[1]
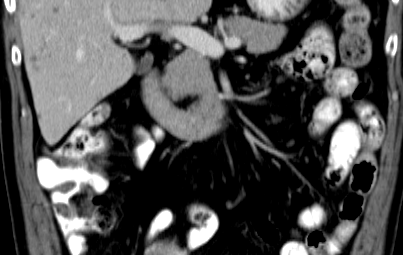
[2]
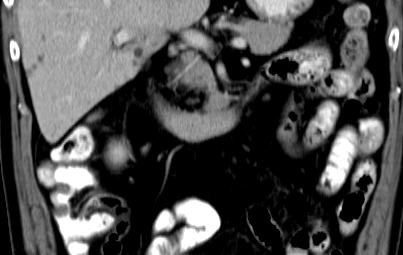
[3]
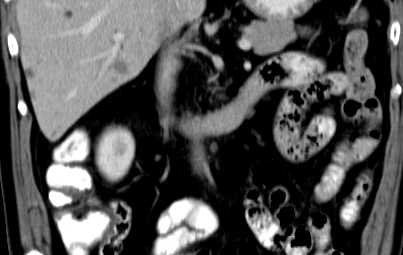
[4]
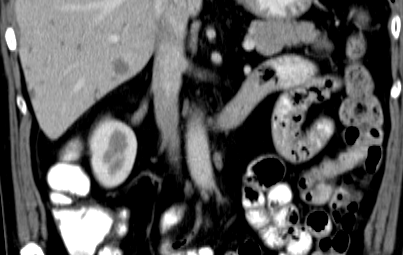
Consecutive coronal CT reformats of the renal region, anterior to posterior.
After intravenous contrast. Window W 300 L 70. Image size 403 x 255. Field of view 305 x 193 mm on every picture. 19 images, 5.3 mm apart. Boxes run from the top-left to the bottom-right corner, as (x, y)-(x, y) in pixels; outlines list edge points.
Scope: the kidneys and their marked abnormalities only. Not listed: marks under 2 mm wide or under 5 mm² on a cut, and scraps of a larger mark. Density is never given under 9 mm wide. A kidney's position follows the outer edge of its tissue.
Right kidney: first seen on image 2. Images 1 to 4: no abnormality recorded.
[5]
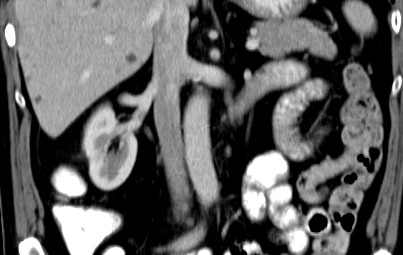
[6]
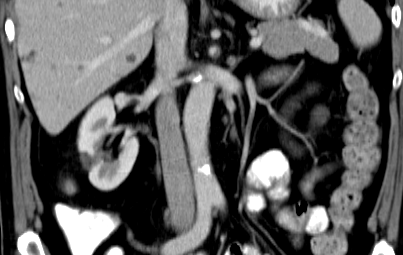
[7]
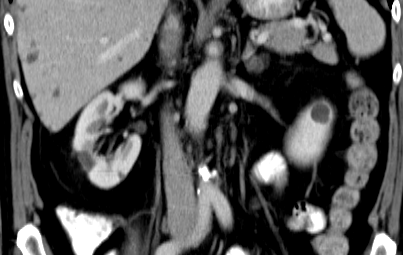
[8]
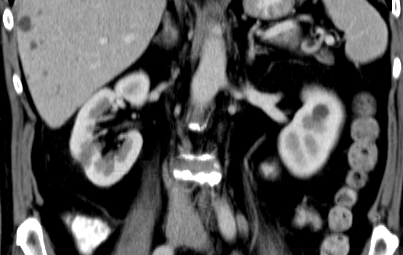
The left kidney comes into view on image 7. Image 7: left kidney outline (326, 103) (331, 106) (334, 115) (328, 138) (318, 157) (313, 162) (300, 166) (293, 162) (289, 157) (287, 150) (289, 135) (292, 133) (302, 113) (313, 104) (314, 107) (312, 110) (312, 116) (315, 121) (322, 125) (326, 124) (329, 121) (330, 114). Abnormality of the right kidney, medial lower pole, 6 x 4 mm, on image 7 at (117, 171)-(125, 181). The right kidney has an abnormality of 17 x 11 mm, lateral lower pole, on images 6 to 8, widest on image 7 at (77, 149)-(96, 173); mean about 25 HU, hypodense to the adjacent parenchyma (140 HU). The left kidney has an abnormality of 18 x 14 mm, anterior part, at the junction of the lower pole and interpolar region, on images 6 to 8, widest on image 7 at (310, 102)-(331, 126); average density 20 HU, lower than the kidney tissue beside it (about 140 HU).
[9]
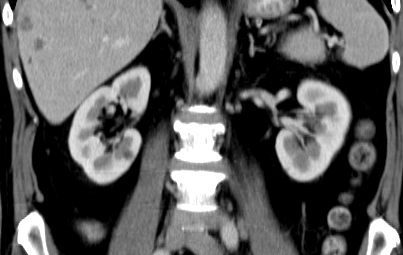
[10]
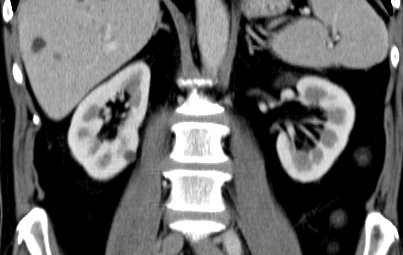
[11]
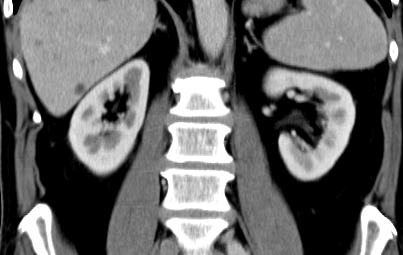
On image 10, right kidney outline (139, 61) (143, 61) (150, 69) (151, 82) (150, 90) (148, 93) (147, 111) (138, 129) (137, 148) (135, 153) (129, 149) (126, 151) (125, 158) (128, 164) (119, 173) (108, 180) (100, 181) (91, 177) (85, 168) (73, 156) (68, 142) (69, 128) (74, 113) (82, 101) (91, 91) (93, 91) (95, 88) (108, 81) (123, 69) and left kidney (274, 74)-(357, 186). Abnormality of the right kidney, posteromedial part, at the junction of the lower pole and interpolar region, 10 x 8 mm, on images 9 to 10, widest on image 10 at (123, 148)-(137, 163).
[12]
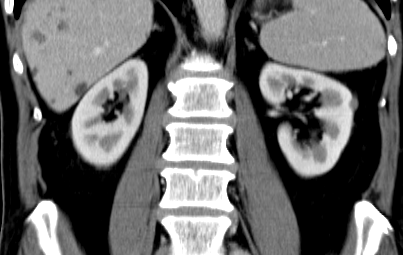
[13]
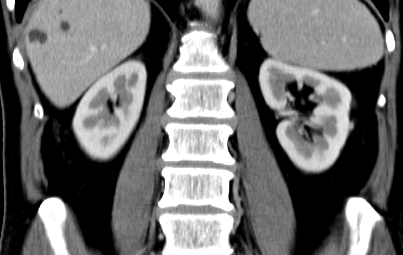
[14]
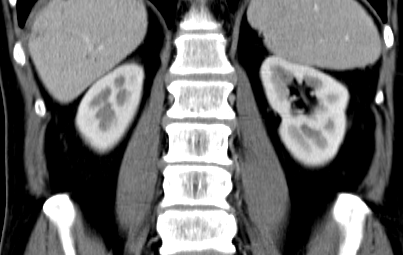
Image 13: right kidney (71, 56)-(149, 162) and left kidney (256, 56)-(354, 175). 10 x 7 mm abnormality of the left kidney, lateral interpolar region, seen on image 12, (348, 96)-(360, 112).
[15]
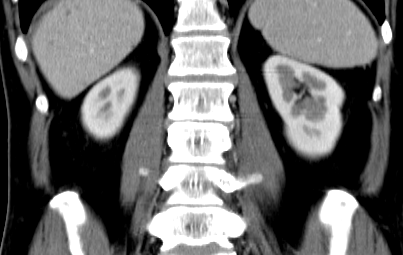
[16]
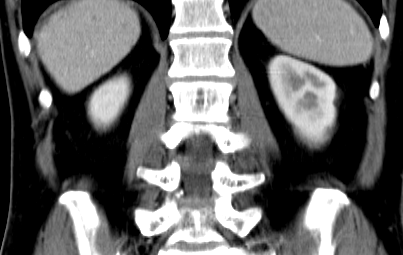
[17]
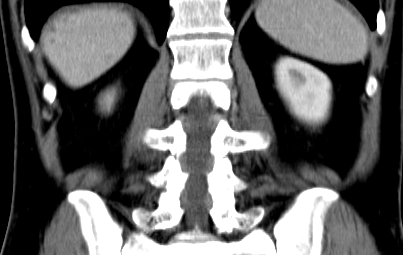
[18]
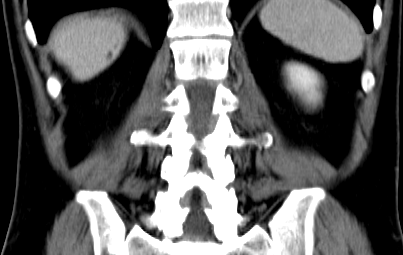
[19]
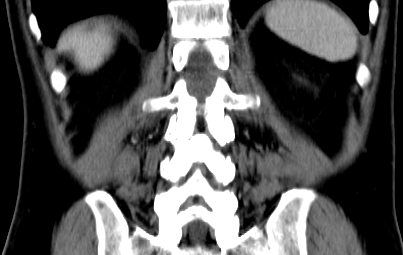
Image 16: right kidney (87, 75)-(130, 131) and left kidney (266, 53)-(339, 146). The left kidney has an abnormality of 9 x 7 mm, posterolateral part, at the junction of the interpolar region and upper pole, on image 16 at (331, 96)-(343, 108). The right kidney ends on image 17. Left kidney: last seen on image 18.
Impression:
Right kidney: about 11 cm long, about 160 mL of kidney tissue, three marked abnormalities.
Left kidney: about 10.5 cm long, about 150 mL of kidney tissue, three marked abnormalities seen on these images.